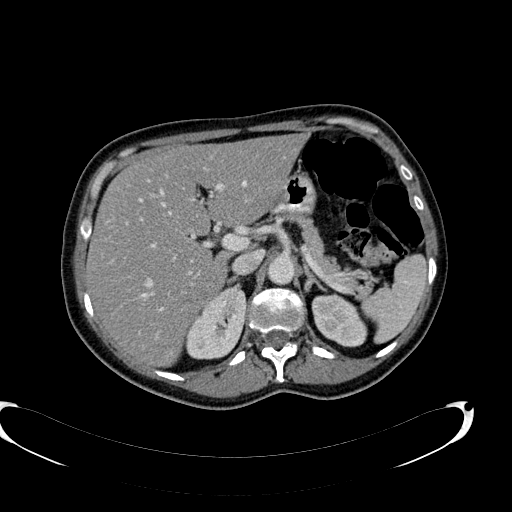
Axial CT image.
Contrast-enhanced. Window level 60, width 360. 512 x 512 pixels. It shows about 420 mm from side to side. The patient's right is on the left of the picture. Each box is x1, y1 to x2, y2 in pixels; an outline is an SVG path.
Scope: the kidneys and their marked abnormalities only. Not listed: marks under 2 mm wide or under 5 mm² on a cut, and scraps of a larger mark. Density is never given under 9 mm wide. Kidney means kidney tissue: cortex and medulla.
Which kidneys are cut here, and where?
Right kidney tissue: x1=186 y1=288 x2=248 y2=360, cut through its upper third. Left kidney x1=310 y1=294 x2=369 y2=348, cut through its upper third.
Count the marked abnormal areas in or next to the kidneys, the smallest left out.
None.
No abnormality is recorded in either kidney on this cut.